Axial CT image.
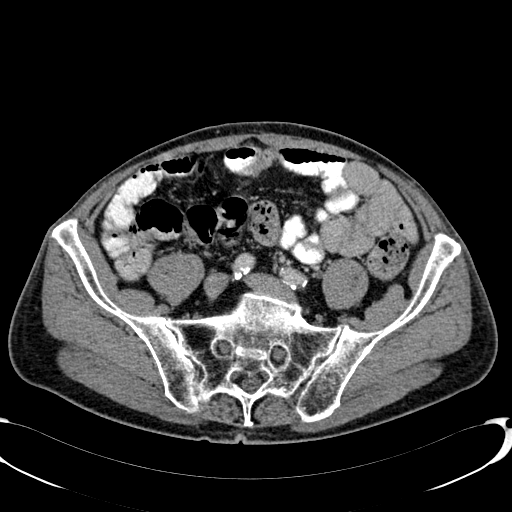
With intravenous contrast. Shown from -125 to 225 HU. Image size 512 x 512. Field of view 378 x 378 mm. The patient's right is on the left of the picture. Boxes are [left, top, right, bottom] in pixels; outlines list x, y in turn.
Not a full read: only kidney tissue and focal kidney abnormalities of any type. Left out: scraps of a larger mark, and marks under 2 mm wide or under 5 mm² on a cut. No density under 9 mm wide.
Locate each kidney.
This slice is roughly 4 cm below the level of the kidneys and shows no kidney.
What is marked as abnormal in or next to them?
None.